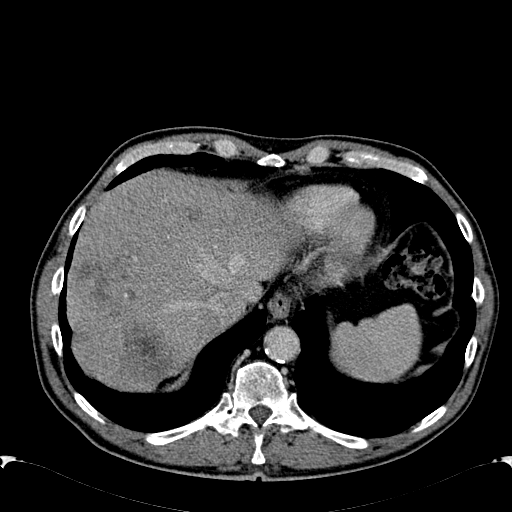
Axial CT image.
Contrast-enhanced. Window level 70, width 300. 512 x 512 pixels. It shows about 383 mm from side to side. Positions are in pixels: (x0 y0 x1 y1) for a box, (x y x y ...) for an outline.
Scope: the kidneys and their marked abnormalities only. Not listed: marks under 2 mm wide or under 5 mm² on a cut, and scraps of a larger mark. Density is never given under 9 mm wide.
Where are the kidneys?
No kidney is on this slice, which lies about 3 cm above the level of the kidneys.
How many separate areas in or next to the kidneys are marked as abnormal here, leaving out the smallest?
None.